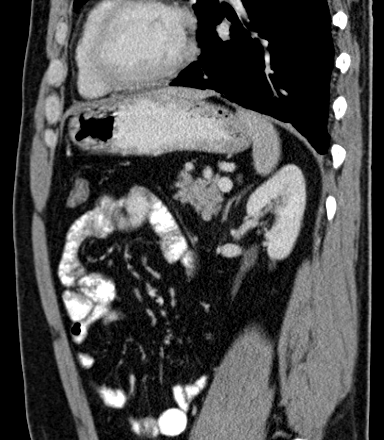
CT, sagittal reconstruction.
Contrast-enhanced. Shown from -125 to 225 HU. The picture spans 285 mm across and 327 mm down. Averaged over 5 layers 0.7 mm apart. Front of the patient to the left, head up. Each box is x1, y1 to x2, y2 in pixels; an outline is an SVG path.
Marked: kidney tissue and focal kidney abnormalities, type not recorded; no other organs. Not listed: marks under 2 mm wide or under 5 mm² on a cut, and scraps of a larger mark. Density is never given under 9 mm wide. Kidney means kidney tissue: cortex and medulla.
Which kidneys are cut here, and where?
Left kidney x1=245 y1=163 x2=307 y2=263.
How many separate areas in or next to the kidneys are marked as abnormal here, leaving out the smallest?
None.
The left kidney shows no marked focal abnormality here.